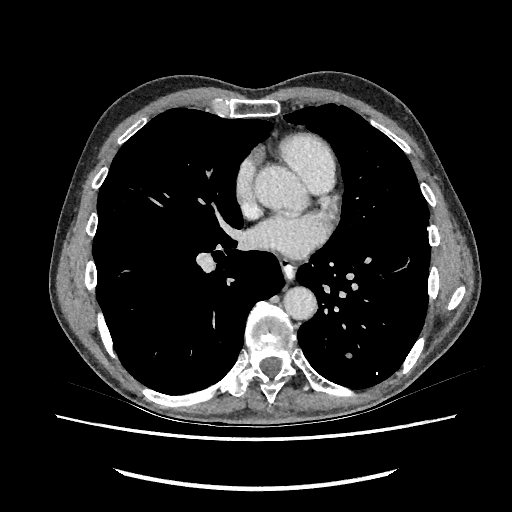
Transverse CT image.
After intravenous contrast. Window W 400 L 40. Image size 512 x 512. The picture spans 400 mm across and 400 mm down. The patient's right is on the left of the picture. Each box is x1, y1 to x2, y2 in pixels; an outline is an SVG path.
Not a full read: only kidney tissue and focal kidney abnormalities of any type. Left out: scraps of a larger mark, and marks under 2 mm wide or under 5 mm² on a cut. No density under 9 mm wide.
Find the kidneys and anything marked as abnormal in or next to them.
This slice is about 11 cm above the level of the kidneys and shows no kidney.